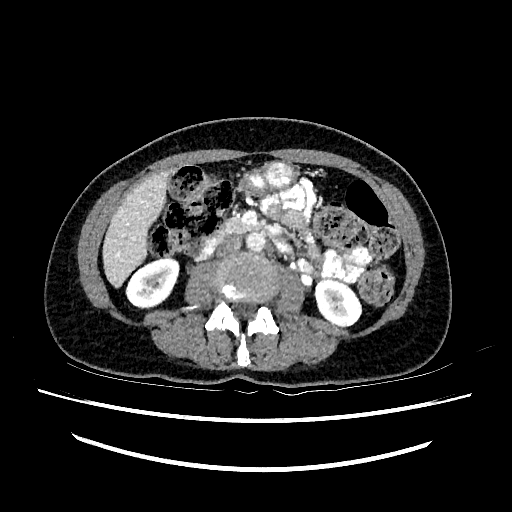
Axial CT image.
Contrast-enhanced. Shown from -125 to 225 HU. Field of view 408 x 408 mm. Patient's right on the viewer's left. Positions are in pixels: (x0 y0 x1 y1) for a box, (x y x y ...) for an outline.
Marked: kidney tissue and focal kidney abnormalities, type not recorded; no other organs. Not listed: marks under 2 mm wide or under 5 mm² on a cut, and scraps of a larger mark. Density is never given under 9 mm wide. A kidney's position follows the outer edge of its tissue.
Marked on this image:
Right kidney tissue: outline (162 259 173 259 179 264 180 267 177 279 172 286 170 294 160 303 151 308 138 308 134 306 127 298 127 285 129 281 139 270 144 268 148 264); the slice crosses its lower third. Left kidney tissue: outline (321 280 336 280 348 286 352 290 361 306 360 317 356 323 346 327 340 327 327 321 323 317 319 309 316 297 317 284), cut through its lower third.
No focal abnormality is marked in either kidney on this image.